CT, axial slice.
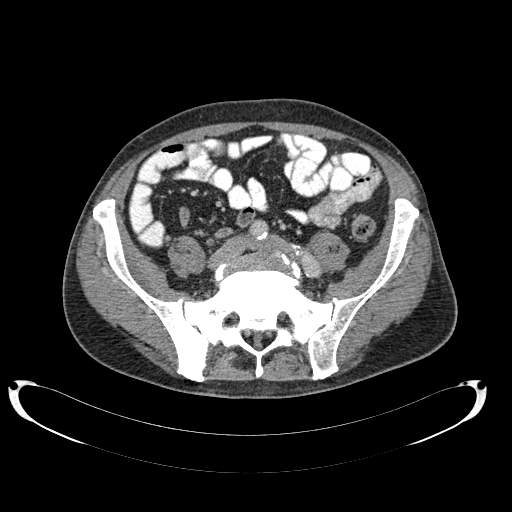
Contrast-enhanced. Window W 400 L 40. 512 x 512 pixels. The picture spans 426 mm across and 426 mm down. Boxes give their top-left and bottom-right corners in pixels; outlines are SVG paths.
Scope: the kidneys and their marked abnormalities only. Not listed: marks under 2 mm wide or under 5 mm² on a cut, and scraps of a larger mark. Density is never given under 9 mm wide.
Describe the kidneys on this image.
This slice is roughly 6 cm below the level of the kidneys and shows no kidney.